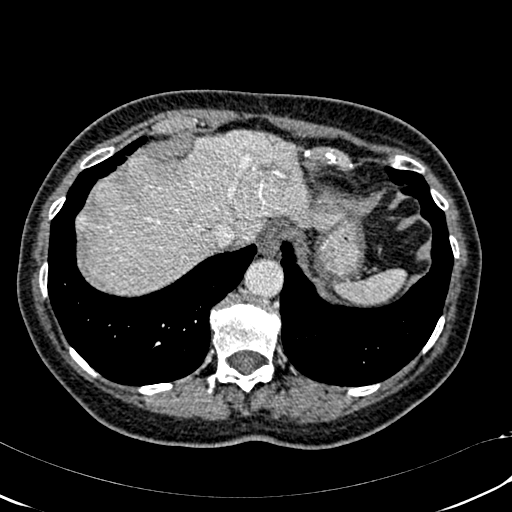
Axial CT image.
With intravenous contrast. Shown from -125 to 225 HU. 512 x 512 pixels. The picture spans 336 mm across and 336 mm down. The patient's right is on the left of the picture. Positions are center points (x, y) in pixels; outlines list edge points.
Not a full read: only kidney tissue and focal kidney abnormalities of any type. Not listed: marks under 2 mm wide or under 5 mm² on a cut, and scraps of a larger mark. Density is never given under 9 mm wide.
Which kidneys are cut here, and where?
This slice is roughly 3 cm above the level of the kidneys and shows no kidney.
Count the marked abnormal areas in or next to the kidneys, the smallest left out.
None.